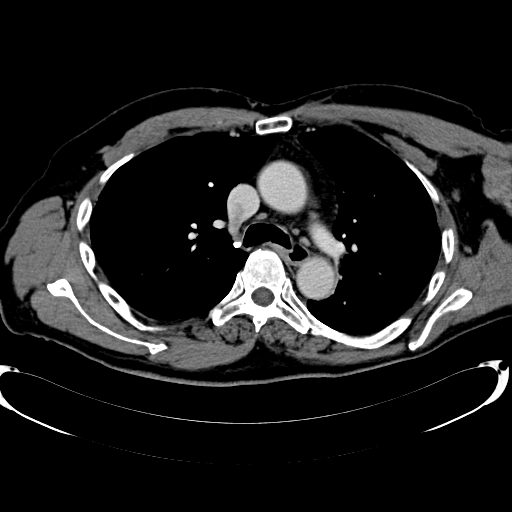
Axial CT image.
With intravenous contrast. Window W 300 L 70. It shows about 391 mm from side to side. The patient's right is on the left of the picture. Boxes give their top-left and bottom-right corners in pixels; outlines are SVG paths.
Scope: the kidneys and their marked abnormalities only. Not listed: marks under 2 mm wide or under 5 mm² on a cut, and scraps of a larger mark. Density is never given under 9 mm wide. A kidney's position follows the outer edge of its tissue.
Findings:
No kidney is on this slice, which lies about 19 cm above the level of the kidneys.